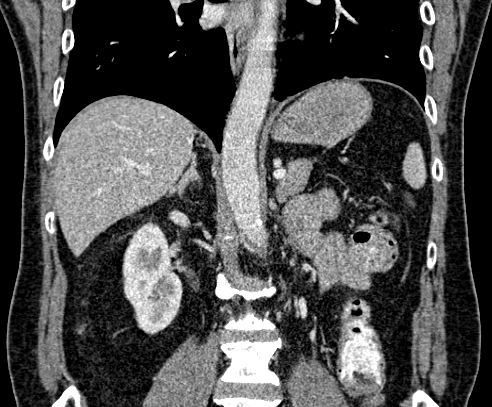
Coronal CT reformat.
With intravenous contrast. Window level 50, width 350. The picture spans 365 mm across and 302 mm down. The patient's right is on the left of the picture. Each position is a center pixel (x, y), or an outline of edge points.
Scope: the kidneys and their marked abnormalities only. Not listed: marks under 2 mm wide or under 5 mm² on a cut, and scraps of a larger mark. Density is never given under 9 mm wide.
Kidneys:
Right kidney tissue: outline (145, 225) (154, 225) (161, 229) (167, 242) (167, 246) (172, 252) (169, 259) (169, 261) (171, 263) (171, 270) (175, 275) (179, 277) (182, 286) (181, 299) (178, 304) (178, 308) (175, 315) (169, 324) (154, 335) (150, 335) (145, 332) (140, 327) (138, 313) (135, 304) (129, 297) (126, 296) (126, 281) (124, 279) (124, 267) (126, 264) (125, 258) (128, 247) (135, 236) (141, 230) (141, 228). The left kidney is not seen on this cut.
No abnormality is recorded in the right kidney on this cut.